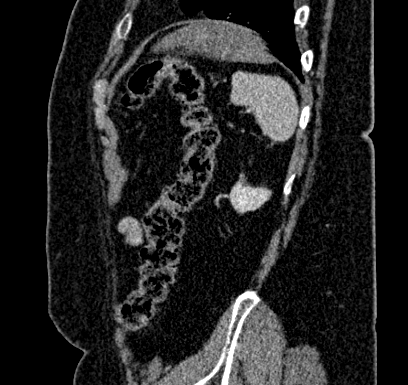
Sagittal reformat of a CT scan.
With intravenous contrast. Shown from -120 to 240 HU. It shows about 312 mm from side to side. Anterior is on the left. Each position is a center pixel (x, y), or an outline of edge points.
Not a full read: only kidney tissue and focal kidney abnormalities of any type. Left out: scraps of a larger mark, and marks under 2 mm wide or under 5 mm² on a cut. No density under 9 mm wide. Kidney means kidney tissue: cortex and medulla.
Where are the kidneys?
Left kidney tissue: outline (235, 186) (253, 187) (269, 190) (270, 196) (262, 205) (256, 209) (253, 210) (237, 210) (232, 204) (231, 201) (231, 191).
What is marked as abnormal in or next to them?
The left kidney shows no marked focal abnormality here.